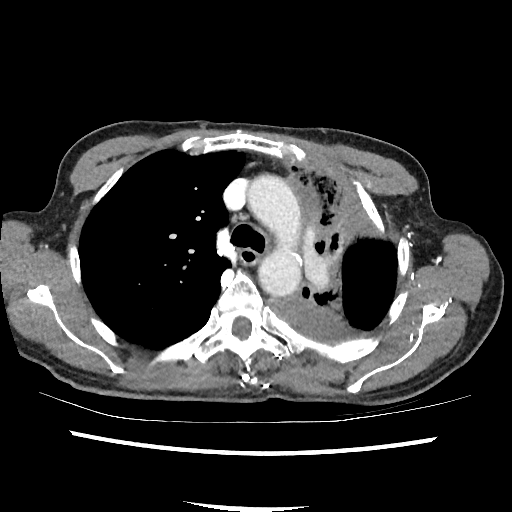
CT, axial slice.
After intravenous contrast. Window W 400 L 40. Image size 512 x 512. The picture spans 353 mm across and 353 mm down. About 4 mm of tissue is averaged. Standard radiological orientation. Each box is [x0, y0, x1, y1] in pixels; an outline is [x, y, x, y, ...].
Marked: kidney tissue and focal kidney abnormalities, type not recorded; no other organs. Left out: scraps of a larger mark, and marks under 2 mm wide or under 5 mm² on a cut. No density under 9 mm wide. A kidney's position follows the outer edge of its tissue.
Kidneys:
No kidney is on this slice, which lies about 17 cm above the level of the kidneys.